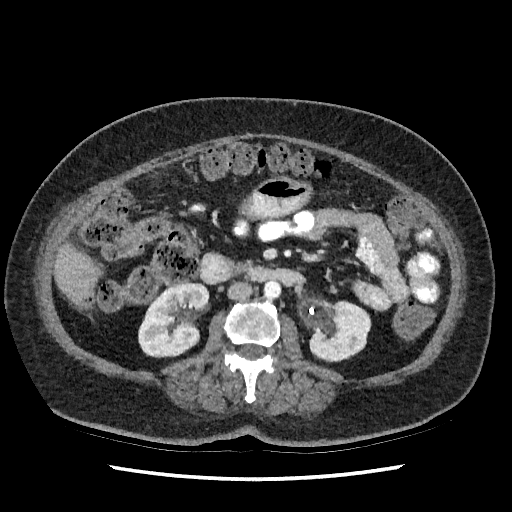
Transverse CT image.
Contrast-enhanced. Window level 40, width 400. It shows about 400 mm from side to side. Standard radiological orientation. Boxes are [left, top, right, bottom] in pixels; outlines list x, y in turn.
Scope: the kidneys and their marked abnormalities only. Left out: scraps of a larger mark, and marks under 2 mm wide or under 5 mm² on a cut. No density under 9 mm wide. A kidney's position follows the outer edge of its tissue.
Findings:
Right kidney tissue: outline [182, 283, 204, 285, 207, 289, 207, 292, 209, 293, 209, 300, 207, 301, 207, 305, 204, 308, 191, 308, 188, 306, 187, 303, 186, 305, 184, 303, 182, 305, 179, 305, 170, 315, 171, 316, 173, 316, 174, 319, 173, 323, 170, 325, 170, 328, 172, 329, 170, 331, 172, 332, 173, 329, 177, 328, 179, 325, 188, 324, 197, 330, 197, 342, 182, 355, 147, 355, 141, 347, 138, 336, 139, 329, 141, 327, 143, 320, 145, 319, 148, 307, 166, 289]. Left kidney tissue: outline [342, 301, 353, 303, 354, 305, 361, 307, 363, 310, 367, 312, 367, 314, 370, 316, 371, 321, 370, 332, 367, 334, 365, 347, 355, 355, 348, 358, 344, 358, 343, 360, 325, 360, 324, 358, 316, 356, 311, 351, 310, 340, 312, 333, 314, 332, 315, 328, 320, 328, 321, 331, 327, 337, 333, 336, 335, 330, 337, 329, 337, 327, 335, 326, 335, 320, 338, 318, 338, 315, 334, 311, 334, 305, 335, 303].
No focal abnormality is marked in either kidney on this image.